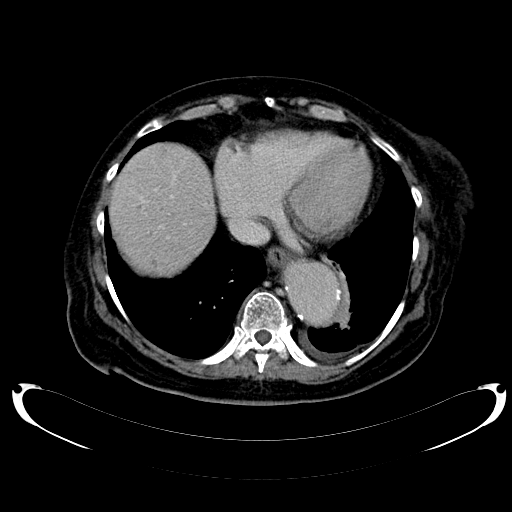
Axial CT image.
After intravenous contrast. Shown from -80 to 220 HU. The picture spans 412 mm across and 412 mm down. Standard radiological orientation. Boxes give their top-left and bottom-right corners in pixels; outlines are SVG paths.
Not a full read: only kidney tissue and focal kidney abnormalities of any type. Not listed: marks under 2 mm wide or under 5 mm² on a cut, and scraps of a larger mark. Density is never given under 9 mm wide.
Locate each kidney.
No kidney is on this slice, which lies roughly 6 cm above the level of the kidneys.
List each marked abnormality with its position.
None.